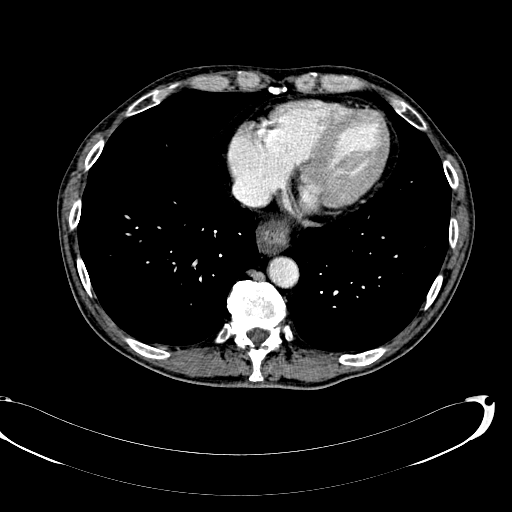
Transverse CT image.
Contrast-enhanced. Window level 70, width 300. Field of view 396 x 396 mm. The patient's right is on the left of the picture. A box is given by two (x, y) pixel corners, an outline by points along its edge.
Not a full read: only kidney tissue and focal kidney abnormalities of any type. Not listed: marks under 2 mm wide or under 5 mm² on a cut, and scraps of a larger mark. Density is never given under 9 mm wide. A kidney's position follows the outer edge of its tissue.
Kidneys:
No kidney is on this slice, which lies roughly 6 cm above the level of the kidney.